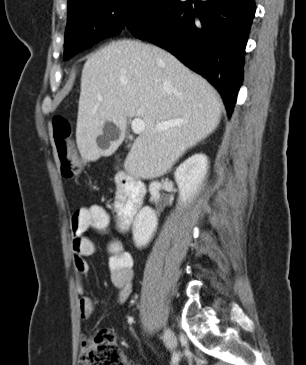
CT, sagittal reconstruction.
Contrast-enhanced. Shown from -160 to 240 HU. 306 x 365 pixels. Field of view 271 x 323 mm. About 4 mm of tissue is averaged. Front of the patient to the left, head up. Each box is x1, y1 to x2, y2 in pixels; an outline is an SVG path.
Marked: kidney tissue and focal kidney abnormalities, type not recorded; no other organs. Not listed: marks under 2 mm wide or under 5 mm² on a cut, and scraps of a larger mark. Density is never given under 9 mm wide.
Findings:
Right kidney tissue: in two parts, outline M147 206L152 208L158 219L157 226L155 232L147 244L137 245L134 238L135 220L142 209Z and outline M197 153H203L207 158L208 162L207 173L195 195L190 200L183 201L181 199L179 186L175 178V171L182 162L190 156Z.
The right kidney shows no marked abnormality here.